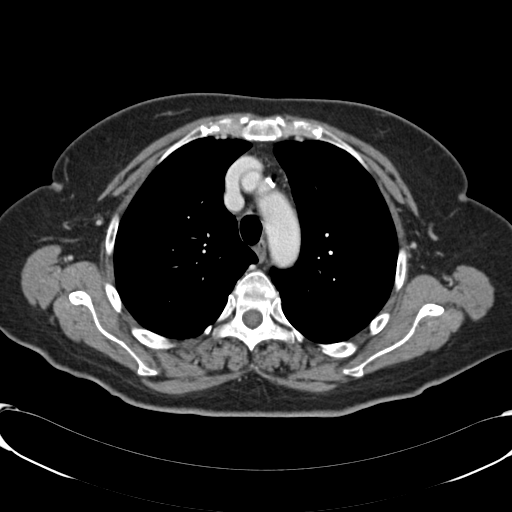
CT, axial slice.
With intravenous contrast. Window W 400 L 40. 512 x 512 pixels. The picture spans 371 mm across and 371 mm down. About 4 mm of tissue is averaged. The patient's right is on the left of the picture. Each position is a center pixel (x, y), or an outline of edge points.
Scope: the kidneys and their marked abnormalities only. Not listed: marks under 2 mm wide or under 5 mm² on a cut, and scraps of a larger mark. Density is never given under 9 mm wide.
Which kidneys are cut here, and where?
No kidney is on this slice, which lies roughly 17 cm above the level of the kidneys.
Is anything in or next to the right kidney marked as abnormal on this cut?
No.
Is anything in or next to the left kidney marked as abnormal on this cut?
No.